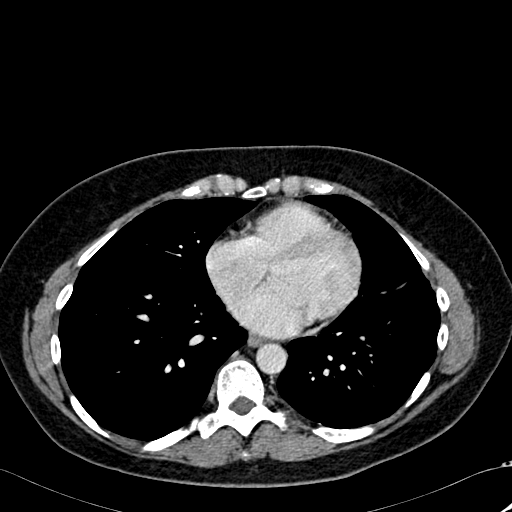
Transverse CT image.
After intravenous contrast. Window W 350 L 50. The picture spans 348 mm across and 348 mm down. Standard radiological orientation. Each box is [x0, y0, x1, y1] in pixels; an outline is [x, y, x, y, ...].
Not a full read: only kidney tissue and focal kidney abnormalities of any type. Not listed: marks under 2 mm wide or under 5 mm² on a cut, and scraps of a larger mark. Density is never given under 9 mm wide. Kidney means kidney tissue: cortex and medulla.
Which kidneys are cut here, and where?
The slice lies above the level of the kidneys, by about 8 cm; no kidney tissue is cut.
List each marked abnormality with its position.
None.